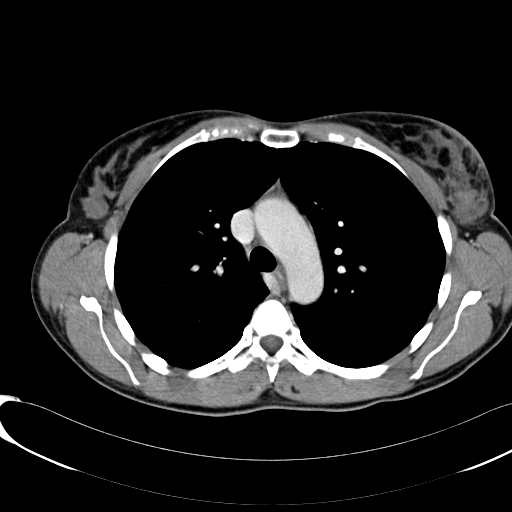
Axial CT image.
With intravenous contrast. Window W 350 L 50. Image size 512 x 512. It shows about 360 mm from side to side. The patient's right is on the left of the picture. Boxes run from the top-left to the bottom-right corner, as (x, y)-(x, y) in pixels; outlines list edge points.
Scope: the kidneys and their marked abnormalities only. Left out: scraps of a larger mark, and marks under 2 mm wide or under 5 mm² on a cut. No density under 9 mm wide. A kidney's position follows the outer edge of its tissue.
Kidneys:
No kidney is on this slice, which lies about 16 cm above the level of the kidneys.